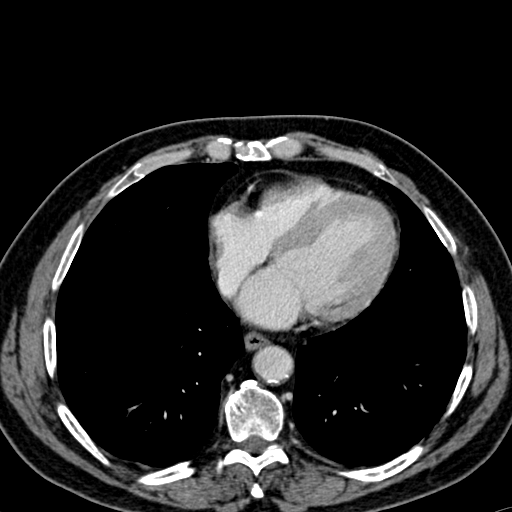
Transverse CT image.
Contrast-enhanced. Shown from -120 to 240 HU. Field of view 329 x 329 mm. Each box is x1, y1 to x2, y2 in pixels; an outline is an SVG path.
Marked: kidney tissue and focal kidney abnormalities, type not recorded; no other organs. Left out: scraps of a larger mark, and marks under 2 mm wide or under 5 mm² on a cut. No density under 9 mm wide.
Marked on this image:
This slice is about 6 cm above the level of the kidneys and shows no kidney.